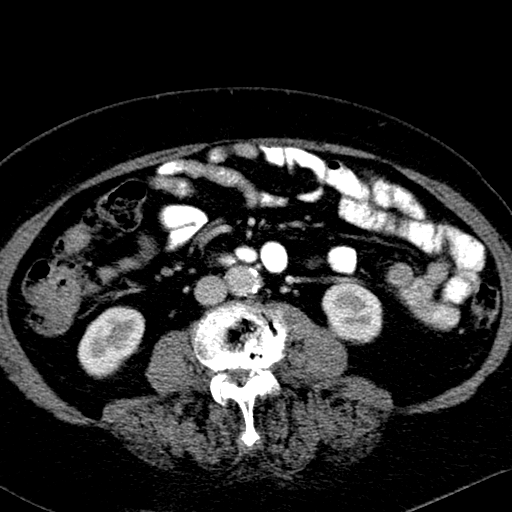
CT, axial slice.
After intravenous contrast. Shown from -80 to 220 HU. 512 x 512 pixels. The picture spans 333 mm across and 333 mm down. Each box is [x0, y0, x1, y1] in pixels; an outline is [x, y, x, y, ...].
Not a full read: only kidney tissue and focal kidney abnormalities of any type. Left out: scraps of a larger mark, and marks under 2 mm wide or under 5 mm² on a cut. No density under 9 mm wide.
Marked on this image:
Right kidney tissue: outline [112, 308, 129, 308, 137, 311, 145, 320, 145, 331, 143, 332, 143, 335, 141, 336, 140, 341, 138, 342, 137, 347, 135, 348, 135, 351, 123, 361, 123, 363, 120, 365, 117, 371, 113, 372, 111, 375, 107, 375, 106, 377, 95, 377, 94, 375, 89, 374, 86, 371, 85, 367, 81, 364, 80, 356, 78, 355, 78, 352, 80, 351, 80, 343, 83, 337, 85, 336, 89, 326, 100, 315, 104, 314, 106, 311], at the level of its lower third. Left kidney tissue: outline [340, 283, 358, 283, 364, 288, 366, 288, 368, 291, 372, 292, 380, 301, 381, 316, 383, 317, 383, 324, 381, 325, 380, 334, 377, 337, 373, 338, 371, 341, 346, 340, 345, 338, 338, 337, 335, 334, 334, 330, 332, 329, 331, 324, 329, 323, 329, 318, 327, 317, 323, 309, 323, 298, 326, 292, 332, 286], at the level of its lower third.
No focal abnormality is marked in either kidney on this image.